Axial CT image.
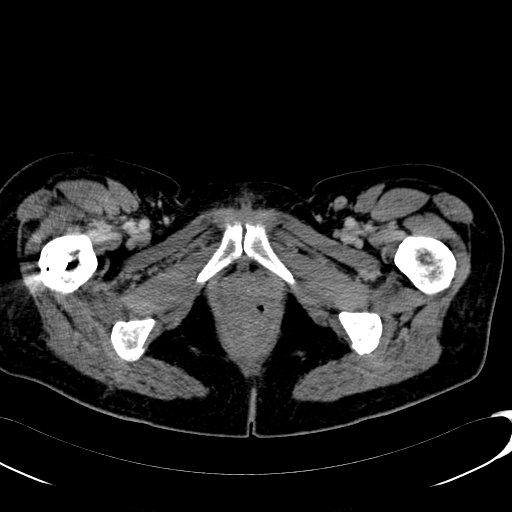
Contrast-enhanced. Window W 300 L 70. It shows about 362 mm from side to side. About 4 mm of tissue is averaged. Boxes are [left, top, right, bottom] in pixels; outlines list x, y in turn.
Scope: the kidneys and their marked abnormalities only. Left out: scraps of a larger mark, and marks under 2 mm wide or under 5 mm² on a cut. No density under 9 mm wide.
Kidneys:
The slice lies below the level of the kidneys, by roughly 24 cm; no kidney tissue is cut.